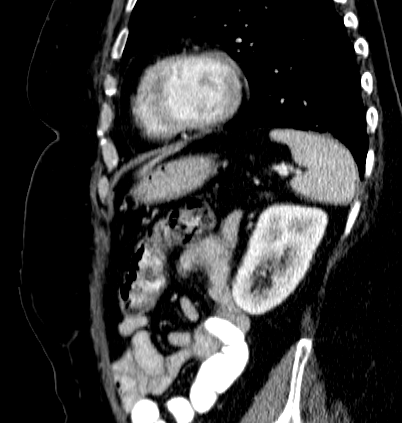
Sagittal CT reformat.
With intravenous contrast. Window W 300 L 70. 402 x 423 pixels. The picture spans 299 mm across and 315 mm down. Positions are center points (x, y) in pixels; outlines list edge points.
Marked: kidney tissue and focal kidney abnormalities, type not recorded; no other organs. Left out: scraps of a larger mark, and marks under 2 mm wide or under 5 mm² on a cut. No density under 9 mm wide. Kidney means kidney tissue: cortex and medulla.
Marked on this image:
Left kidney tissue: outline (279, 204) (291, 204) (294, 206) (318, 208) (327, 216) (327, 227) (325, 229) (324, 236) (313, 255) (312, 261) (309, 265) (307, 272) (304, 275) (304, 278) (300, 281) (292, 293) (278, 306) (276, 306) (265, 314) (247, 314) (245, 311) (239, 308) (234, 301) (233, 281) (236, 278) (238, 271) (242, 265) (243, 259) (249, 247) (251, 236) (256, 228) (258, 220) (262, 213) (268, 208).
No focal abnormality is recorded in the left kidney on this cut.